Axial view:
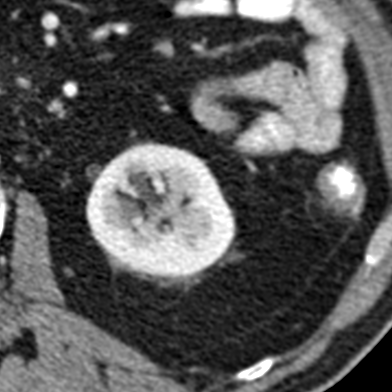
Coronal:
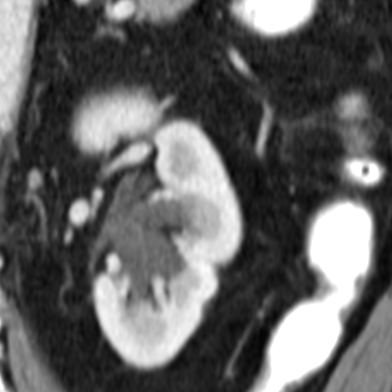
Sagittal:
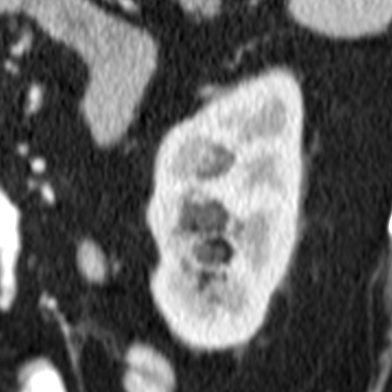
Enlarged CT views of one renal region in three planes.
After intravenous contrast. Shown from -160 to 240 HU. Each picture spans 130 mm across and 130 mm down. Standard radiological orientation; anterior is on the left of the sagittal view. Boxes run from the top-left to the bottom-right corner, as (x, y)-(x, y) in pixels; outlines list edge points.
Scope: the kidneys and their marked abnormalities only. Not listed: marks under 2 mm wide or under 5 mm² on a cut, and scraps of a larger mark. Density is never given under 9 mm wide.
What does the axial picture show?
Left kidney tissue: outline (148, 142) (154, 146) (169, 146) (179, 150) (186, 150) (187, 153) (193, 155) (197, 161) (205, 163) (209, 171) (215, 175) (220, 195) (223, 196) (226, 203) (230, 205) (235, 226) (235, 235) (230, 251) (228, 251) (215, 266) (210, 266) (205, 273) (193, 277) (154, 277) (152, 275) (133, 273) (132, 270) (126, 266) (121, 266) (119, 262) (97, 242) (95, 232) (91, 229) (90, 222) (86, 218) (86, 201) (90, 199) (90, 191) (95, 187) (97, 175) (102, 172) (115, 157) (122, 154) (124, 150) (132, 146) (145, 146).
The left kidney shows no marked focal abnormality here.
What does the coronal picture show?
Left kidney tissue: outline (115, 98) (145, 99) (154, 107) (160, 125) (164, 125) (169, 122) (186, 122) (191, 123) (203, 133) (216, 151) (225, 175) (230, 182) (240, 209) (242, 224) (239, 244) (230, 261) (221, 265) (218, 269) (216, 292) (204, 311) (199, 325) (179, 351) (168, 362) (150, 371) (136, 368) (124, 361) (122, 356) (108, 340) (97, 315) (95, 283) (99, 274) (103, 274) (114, 278) (124, 289) (131, 302) (150, 302) (157, 299) (166, 292) (164, 284) (168, 274) (181, 269) (186, 255) (190, 234) (186, 226) (185, 211) (181, 197) (170, 186) (164, 185) (158, 175) (157, 150) (150, 133) (136, 140) (119, 141) (109, 148) (95, 154) (90, 154) (81, 148) (78, 140) (78, 123) (81, 114) (92, 103) (107, 103).
No focal abnormality is recorded in the left kidney on this cut.
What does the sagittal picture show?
Left kidney tissue: outline (274, 72) (287, 73) (293, 77) (300, 90) (303, 175) (301, 180) (297, 242) (293, 247) (288, 270) (284, 275) (282, 283) (269, 301) (265, 319) (258, 329) (257, 334) (247, 343) (236, 348) (197, 349) (185, 343) (173, 332) (158, 307) (152, 290) (153, 274) (158, 265) (160, 257) (155, 239) (148, 227) (147, 212) (155, 185) (156, 157) (165, 138) (181, 123) (189, 121) (200, 112) (216, 96) (227, 93) (251, 79).
No focal abnormality is marked in the left kidney on this image.